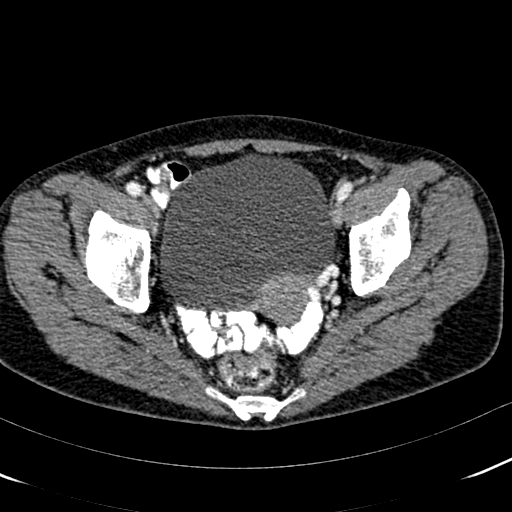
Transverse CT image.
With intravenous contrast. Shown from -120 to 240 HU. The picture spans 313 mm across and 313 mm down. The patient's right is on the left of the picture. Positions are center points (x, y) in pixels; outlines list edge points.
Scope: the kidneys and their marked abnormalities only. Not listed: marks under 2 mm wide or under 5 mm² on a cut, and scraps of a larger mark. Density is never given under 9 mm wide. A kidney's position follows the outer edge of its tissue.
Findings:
No kidney is on this slice, which lies about 14 cm below the level of the kidneys.